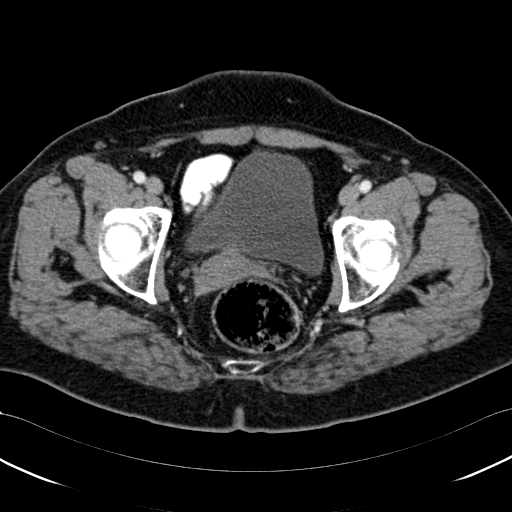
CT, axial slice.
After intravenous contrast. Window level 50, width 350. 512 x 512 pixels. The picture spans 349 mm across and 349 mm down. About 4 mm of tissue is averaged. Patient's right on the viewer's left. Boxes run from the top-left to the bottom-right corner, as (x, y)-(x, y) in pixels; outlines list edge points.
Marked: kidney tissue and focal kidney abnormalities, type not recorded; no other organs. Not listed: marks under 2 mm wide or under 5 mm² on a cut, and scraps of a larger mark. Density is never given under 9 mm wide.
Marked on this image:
This slice is about 14 cm below the level of the kidneys and shows no kidney.